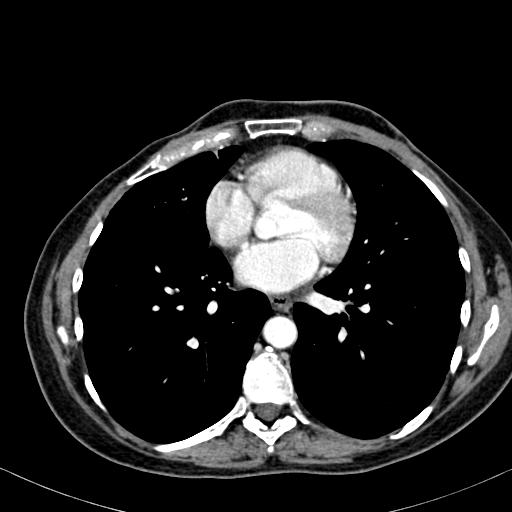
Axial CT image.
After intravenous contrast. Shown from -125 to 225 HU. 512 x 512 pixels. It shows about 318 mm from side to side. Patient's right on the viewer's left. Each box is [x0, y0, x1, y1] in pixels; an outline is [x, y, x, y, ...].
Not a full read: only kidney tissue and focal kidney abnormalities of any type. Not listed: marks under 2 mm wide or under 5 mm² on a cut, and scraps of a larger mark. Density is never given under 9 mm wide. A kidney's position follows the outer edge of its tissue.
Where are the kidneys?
No kidney is on this slice, which lies roughly 10 cm above the level of the kidneys.
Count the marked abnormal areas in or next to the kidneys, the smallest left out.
None.